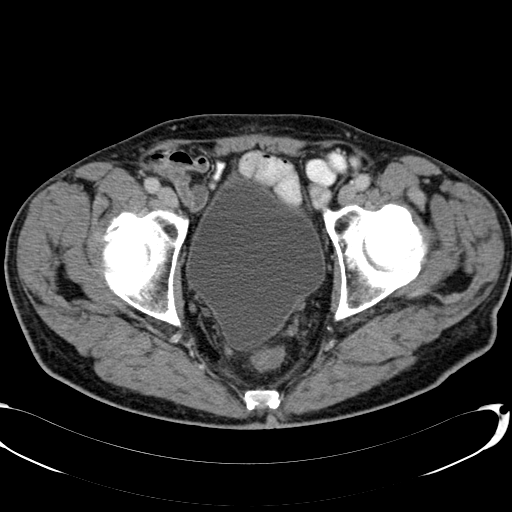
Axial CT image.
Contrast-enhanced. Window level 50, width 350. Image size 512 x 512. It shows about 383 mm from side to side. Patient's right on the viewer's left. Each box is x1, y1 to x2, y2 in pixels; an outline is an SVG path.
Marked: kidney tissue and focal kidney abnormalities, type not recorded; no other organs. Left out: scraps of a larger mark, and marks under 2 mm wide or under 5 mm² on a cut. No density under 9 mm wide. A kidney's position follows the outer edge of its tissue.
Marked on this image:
This slice is roughly 9 cm below the level of the kidneys and shows no kidney.